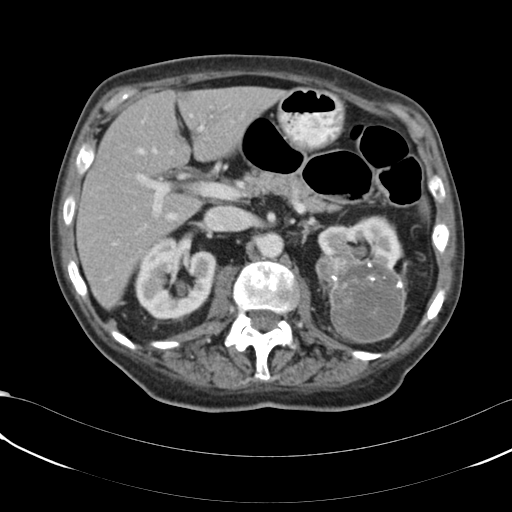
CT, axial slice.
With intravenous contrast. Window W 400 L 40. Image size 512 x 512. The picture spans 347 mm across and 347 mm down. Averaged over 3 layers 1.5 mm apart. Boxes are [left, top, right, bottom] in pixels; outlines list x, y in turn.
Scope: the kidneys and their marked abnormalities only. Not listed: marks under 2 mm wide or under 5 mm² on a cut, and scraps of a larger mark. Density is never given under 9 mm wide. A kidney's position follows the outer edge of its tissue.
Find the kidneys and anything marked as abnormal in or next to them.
Right kidney tissue: [134, 236, 217, 322]. Left kidney tissue: outline [366, 218, 383, 218, 393, 227, 399, 237, 400, 255, 391, 271, 385, 268, 384, 258, 378, 258, 368, 261, 356, 261, 342, 254, 326, 255, 321, 248, 319, 237, 327, 229, 333, 226, 344, 226, 342, 227, 346, 229, 350, 229].
- The left kidney has a focal lesion of 72 x 57 mm, outline [327, 254, 343, 254, 357, 261, 367, 261, 377, 258, 385, 258, 385, 267, 391, 271, 396, 272, 401, 277, 406, 289, 406, 300, 404, 312, 401, 317, 399, 326, 393, 335, 379, 341, 371, 343, 360, 343, 351, 341, 343, 337, 336, 330, 331, 319, 331, 291, 318, 275, 315, 269, 318, 259]; average density 50 HU, hypodense to the adjacent parenchyma (95 HU), with spots above 300 HU.
No focal lesion is recorded in the right kidney on this cut.